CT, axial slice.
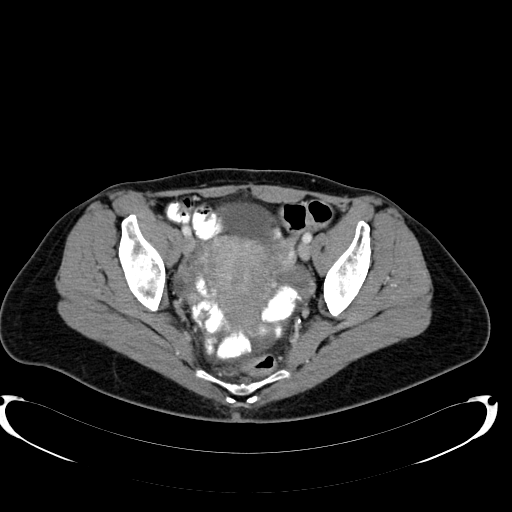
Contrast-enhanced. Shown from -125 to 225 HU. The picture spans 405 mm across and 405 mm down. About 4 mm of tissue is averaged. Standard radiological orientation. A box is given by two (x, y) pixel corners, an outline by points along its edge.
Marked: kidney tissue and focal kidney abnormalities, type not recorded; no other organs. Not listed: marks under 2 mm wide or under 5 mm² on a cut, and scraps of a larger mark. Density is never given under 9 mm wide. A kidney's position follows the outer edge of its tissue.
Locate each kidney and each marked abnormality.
The slice lies below the level of the kidney, by about 13 cm; no kidney tissue is cut.